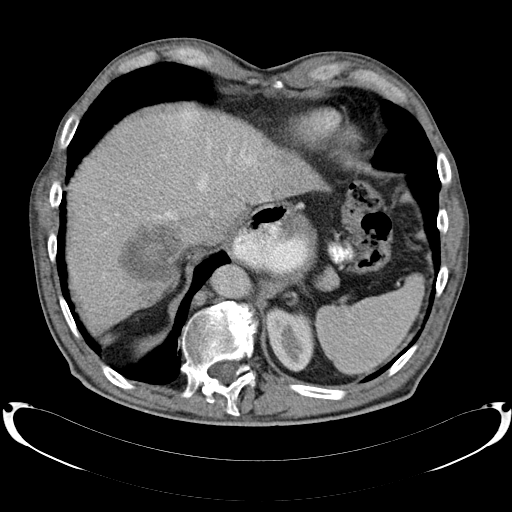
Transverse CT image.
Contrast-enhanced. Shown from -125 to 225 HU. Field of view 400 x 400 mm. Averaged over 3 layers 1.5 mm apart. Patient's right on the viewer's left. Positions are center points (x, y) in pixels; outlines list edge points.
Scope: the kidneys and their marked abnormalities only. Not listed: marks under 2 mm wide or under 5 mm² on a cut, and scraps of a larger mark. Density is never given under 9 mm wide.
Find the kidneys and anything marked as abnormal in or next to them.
The right kidney is not seen on this cut. Left kidney tissue: outline (273, 310) (283, 311) (286, 314) (290, 315) (302, 315) (306, 317) (308, 324) (310, 325) (312, 335) (312, 355) (305, 369) (298, 371) (288, 369) (275, 355) (273, 348) (270, 344) (268, 318) (269, 312), at the level of its upper third.
The left kidney shows no marked focal lesion here.